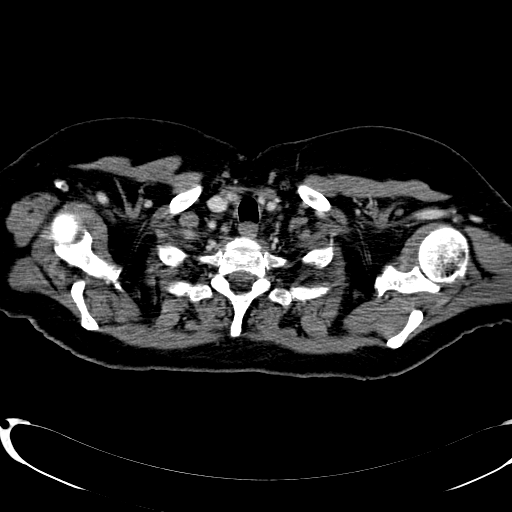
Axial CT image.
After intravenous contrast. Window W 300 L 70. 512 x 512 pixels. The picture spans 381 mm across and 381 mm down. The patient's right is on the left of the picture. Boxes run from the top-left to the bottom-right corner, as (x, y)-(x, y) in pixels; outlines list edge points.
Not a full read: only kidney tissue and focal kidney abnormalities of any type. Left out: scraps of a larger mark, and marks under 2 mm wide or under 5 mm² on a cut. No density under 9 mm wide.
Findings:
The slice lies above the level of the kidneys, by roughly 24 cm; no kidney tissue is cut.